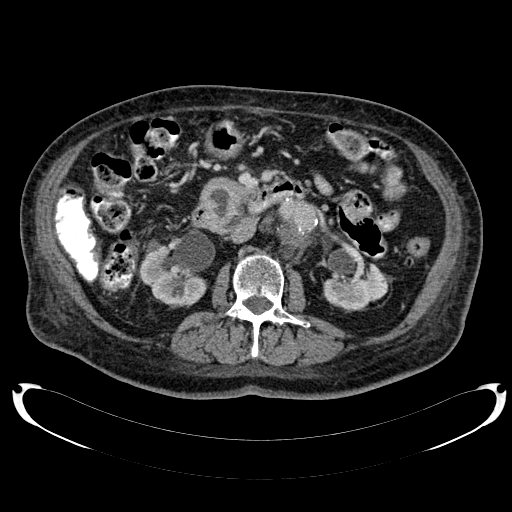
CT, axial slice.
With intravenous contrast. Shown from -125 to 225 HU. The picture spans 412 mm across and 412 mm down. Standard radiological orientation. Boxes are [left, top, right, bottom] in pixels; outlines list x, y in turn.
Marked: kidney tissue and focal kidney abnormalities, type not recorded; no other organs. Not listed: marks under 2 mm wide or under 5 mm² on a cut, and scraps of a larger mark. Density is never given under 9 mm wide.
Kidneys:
Right kidney tissue: outline [163, 246, 167, 247, 168, 252, 164, 258, 163, 264, 165, 267, 167, 267, 169, 271, 172, 271, 172, 273, 174, 275, 176, 274, 180, 280, 184, 280, 186, 277, 193, 276, 201, 278, 205, 282, 204, 295, 201, 297, 199, 301, 197, 301, 194, 304, 191, 304, 190, 306, 185, 306, 184, 304, 184, 306, 174, 306, 173, 304, 167, 304, 160, 301, 159, 299, 154, 297, 153, 288, 143, 281, 142, 273, 140, 278, 140, 267, 142, 266, 145, 257, 148, 253]; the slice crosses its middle third. Left kidney tissue: [321, 261, 390, 313], at the level of its middle third.
15 x 10 mm abnormality of the right kidney, anterior part, at [144, 238, 164, 255]; mean about 30 HU, darker than the nearby kidney tissue (about 105 HU).
15 x 11 mm abnormality of the right kidney, posteromedial part, at [169, 283, 187, 300]; about 10 HU inside, lower than the kidney tissue beside it (about 85 HU).
Left renal abnormality, at [331, 285, 339, 291]; under 5 mm on this cut.
Abnormality of the left kidney, at [338, 296, 345, 302]; under 5 mm on this cut.
10 x 6 mm abnormality of the left kidney, lateral part, at [382, 272, 394, 284].